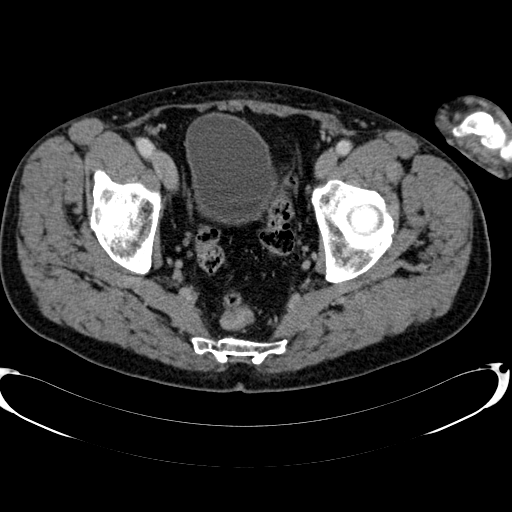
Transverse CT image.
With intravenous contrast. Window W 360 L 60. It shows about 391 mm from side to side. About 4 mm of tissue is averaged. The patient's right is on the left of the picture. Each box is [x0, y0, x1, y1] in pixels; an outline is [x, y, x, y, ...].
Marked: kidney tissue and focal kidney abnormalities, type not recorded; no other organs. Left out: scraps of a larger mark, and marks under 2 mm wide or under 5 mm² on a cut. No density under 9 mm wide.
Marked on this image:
This slice is roughly 14 cm below the level of the kidneys and shows no kidney.